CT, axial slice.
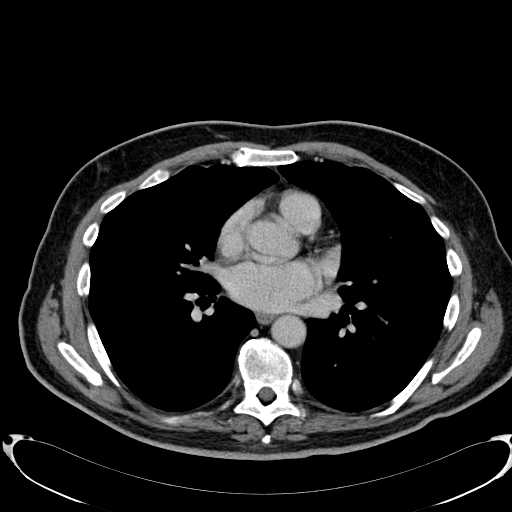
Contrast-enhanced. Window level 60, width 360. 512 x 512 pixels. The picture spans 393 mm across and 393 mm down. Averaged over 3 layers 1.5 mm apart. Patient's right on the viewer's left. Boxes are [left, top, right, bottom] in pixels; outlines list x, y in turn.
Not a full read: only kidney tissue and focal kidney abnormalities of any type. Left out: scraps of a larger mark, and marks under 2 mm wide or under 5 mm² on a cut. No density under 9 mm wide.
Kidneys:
This slice is roughly 14 cm above the level of the kidneys and shows no kidney.